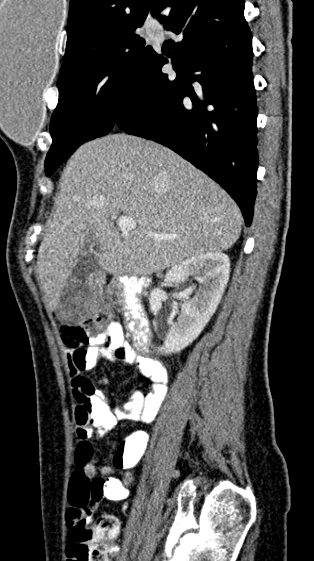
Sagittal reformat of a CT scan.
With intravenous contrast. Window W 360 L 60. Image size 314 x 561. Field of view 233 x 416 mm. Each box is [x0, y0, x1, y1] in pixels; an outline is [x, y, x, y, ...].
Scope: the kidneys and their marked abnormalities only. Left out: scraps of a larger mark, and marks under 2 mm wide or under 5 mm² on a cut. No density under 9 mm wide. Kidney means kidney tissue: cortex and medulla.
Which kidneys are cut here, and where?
Right kidney [159, 248, 232, 355].
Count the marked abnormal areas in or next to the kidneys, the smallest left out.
None.
The right kidney shows no marked lesion here.